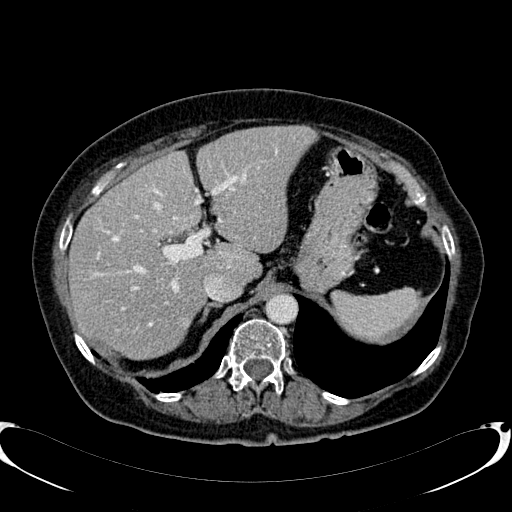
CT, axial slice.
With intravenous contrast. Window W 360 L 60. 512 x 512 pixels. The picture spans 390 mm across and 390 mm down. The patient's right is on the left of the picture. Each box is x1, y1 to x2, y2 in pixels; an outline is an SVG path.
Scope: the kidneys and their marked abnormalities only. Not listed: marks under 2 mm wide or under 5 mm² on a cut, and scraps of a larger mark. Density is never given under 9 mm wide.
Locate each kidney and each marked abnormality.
No kidney is on this slice, which lies less than 3 cm above the level of the kidney.